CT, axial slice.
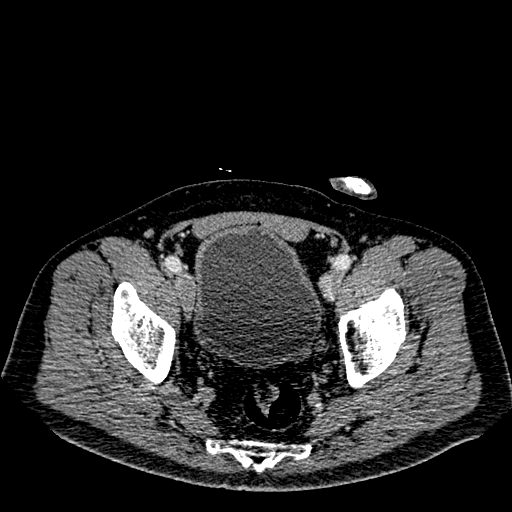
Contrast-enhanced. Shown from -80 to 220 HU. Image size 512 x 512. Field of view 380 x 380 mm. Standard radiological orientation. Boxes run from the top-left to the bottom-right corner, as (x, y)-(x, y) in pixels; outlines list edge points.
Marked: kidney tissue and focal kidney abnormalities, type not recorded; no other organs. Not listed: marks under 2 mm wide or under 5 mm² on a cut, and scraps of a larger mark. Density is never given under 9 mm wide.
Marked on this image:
This slice is roughly 12 cm below the level of the kidney and shows no kidney.